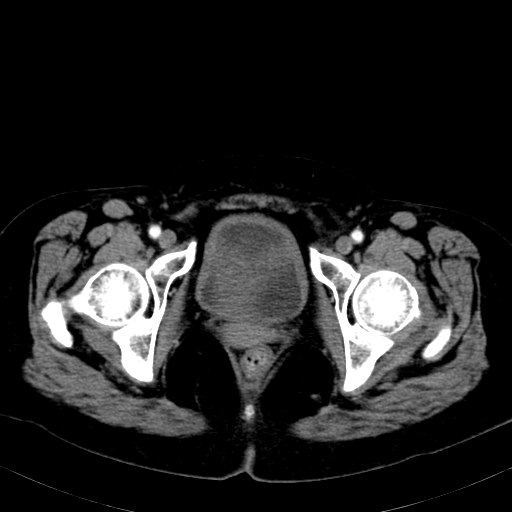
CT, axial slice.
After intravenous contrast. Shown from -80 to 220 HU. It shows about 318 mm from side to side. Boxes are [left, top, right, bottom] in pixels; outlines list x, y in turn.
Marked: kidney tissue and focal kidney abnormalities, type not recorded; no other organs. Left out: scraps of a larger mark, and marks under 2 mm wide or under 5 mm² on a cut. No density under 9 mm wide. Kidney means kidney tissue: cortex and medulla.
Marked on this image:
This slice is roughly 19 cm below the level of the kidneys and shows no kidney.